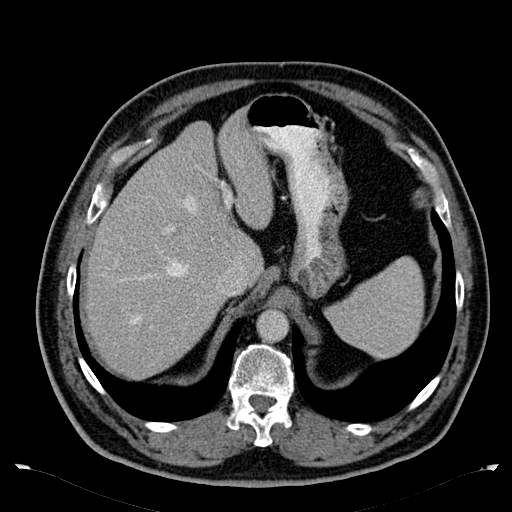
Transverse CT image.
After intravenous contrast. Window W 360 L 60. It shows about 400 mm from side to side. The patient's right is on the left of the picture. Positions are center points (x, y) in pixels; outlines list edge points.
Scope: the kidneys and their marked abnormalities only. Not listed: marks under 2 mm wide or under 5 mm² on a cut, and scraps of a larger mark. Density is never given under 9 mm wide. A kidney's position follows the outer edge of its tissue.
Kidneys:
No kidney is on this slice, which lies less than 3 cm above the level of the kidneys.